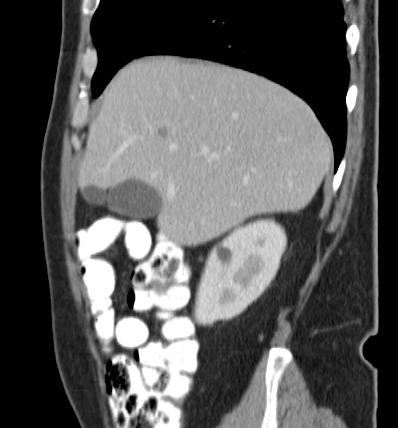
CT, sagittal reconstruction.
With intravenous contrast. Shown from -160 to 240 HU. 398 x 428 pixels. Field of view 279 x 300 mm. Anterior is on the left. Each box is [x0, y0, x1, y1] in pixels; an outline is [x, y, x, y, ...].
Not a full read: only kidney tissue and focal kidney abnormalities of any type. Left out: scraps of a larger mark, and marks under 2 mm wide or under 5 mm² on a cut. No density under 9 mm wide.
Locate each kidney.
Right kidney tissue: outline [260, 220, 269, 220, 277, 223, 284, 231, 286, 238, 286, 246, 280, 258, 279, 269, 274, 276, 273, 280, 262, 294, 237, 316, 225, 321, 216, 321, 210, 325, 203, 325, 199, 323, 195, 318, 195, 305, 197, 300, 198, 289, 210, 252, 215, 247, 216, 256, 219, 261, 224, 264, 228, 263, 233, 256, 228, 248, 221, 246, 220, 243, 234, 230, 252, 222, 258, 222].
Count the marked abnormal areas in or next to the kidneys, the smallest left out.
One.
- 14 x 11 mm focal lesion of the right kidney, anterior interpolar region, at [215, 245, 234, 265]; about 20 HU inside, hypodense to the adjacent parenchyma (150 HU).